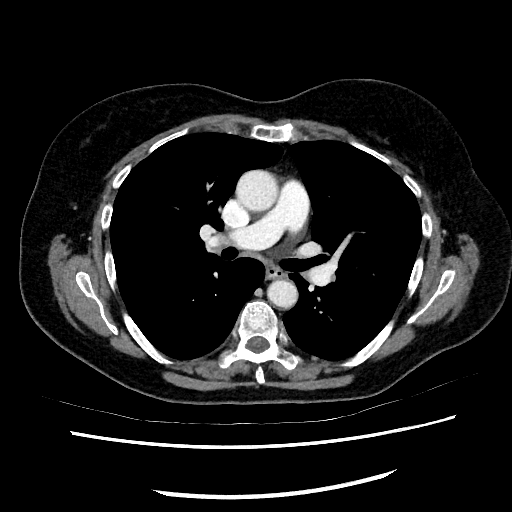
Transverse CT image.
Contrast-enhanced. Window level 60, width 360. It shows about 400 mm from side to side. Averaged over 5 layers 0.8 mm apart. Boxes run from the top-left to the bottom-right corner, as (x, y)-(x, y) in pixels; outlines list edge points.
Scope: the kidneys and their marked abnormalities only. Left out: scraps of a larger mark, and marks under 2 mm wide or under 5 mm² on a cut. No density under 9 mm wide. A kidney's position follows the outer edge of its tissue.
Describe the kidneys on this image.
No kidney is on this slice, which lies about 13 cm above the level of the kidneys.